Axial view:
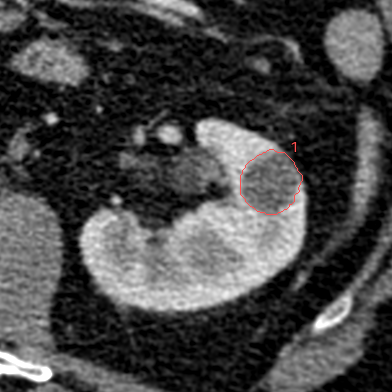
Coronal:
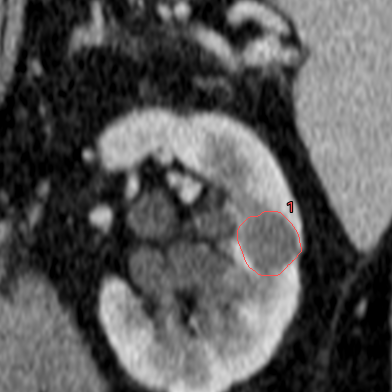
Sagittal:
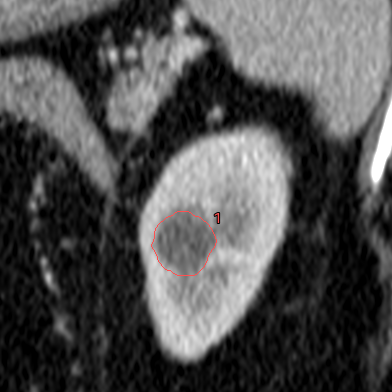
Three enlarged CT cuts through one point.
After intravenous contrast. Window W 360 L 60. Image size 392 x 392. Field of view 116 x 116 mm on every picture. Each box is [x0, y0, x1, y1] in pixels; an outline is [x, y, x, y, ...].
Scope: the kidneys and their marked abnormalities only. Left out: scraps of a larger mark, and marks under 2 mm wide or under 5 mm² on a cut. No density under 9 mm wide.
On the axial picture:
Left kidney tissue: outline [203, 118, 223, 118, 230, 125, 237, 125, 241, 128, 246, 128, 249, 133, 269, 138, 275, 146, 280, 146, 283, 149, 281, 154, 270, 151, 258, 157, 247, 166, 242, 176, 242, 194, 258, 210, 267, 213, 276, 213, 286, 208, 293, 201, 293, 195, 298, 191, 298, 185, 300, 183, 304, 184, 306, 190, 304, 242, 298, 257, 295, 257, 288, 267, 280, 270, 267, 283, 262, 283, 256, 291, 247, 293, 244, 298, 217, 304, 215, 309, 202, 309, 200, 311, 129, 309, 126, 304, 119, 304, 108, 298, 97, 287, 91, 271, 84, 267, 84, 259, 81, 255, 82, 226, 88, 223, 95, 213, 112, 211, 114, 213, 122, 213, 130, 221, 135, 221, 140, 226, 145, 226, 151, 237, 157, 239, 162, 234, 170, 231, 175, 221, 180, 221, 186, 213, 197, 211, 204, 205, 225, 205, 232, 200, 234, 197, 229, 194, 229, 180, 226, 176, 226, 171, 195, 142, 195, 124, 202, 122], at the level of its interpolar region.
1. Abnormality of the left kidney, anterolateral part, 1.8 x 1.7 cm, attenuation near 30 HU, hypodense to the adjacent parenchyma (140 HU).
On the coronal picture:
Left kidney tissue: outline [139, 108, 166, 108, 179, 117, 188, 117, 195, 113, 221, 113, 225, 116, 233, 117, 252, 128, 269, 147, 277, 160, 290, 187, 291, 195, 299, 209, 304, 241, 298, 241, 292, 227, 281, 215, 276, 213, 267, 213, 259, 218, 250, 219, 240, 230, 239, 239, 247, 261, 260, 273, 279, 273, 293, 258, 299, 258, 301, 293, 299, 305, 294, 312, 290, 328, 284, 332, 281, 343, 273, 353, 272, 358, 253, 380, 242, 381, 226, 391, 156, 391, 147, 390, 128, 374, 123, 364, 117, 358, 112, 348, 112, 343, 104, 331, 102, 318, 98, 311, 98, 297, 105, 281, 108, 279, 122, 279, 126, 286, 141, 301, 148, 315, 159, 323, 165, 319, 171, 319, 188, 334, 202, 328, 210, 322, 212, 311, 220, 306, 218, 282, 223, 276, 228, 262, 228, 227, 221, 216, 223, 196, 197, 173, 183, 167, 179, 160, 170, 153, 149, 153, 133, 168, 107, 167, 99, 156, 98, 141, 106, 128, 111, 126, 118, 118, 125, 117].
1. Abnormality of the left kidney, 1.9 x 1.8 cm.
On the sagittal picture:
Left kidney tissue: [136, 123, 294, 365].
1. The left kidney has an abnormality of 1.9 x 1.8 cm, anterior part.
Axial [240, 149, 303, 215], coronal [237, 211, 302, 276] and sagittal [151, 211, 217, 276] show the same abnormality: left kidney, anterolateral part, at the junction of the lower pole and interpolar region, 18 mm wide, 18 mm deep and 18 mm tall on these cuts.